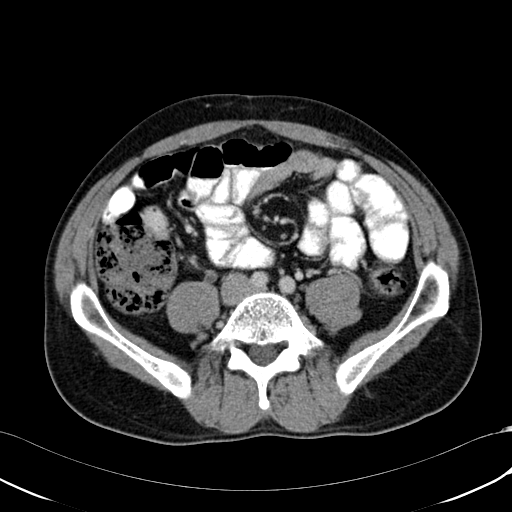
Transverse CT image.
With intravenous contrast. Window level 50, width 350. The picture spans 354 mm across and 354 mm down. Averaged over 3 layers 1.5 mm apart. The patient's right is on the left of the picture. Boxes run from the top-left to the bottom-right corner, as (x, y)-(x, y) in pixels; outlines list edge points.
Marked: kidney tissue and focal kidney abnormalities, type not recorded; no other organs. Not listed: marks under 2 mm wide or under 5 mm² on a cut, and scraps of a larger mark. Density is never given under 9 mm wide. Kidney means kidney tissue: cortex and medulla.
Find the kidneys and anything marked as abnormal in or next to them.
The slice lies below the level of the kidneys, by about 3 cm; no kidney tissue is cut.